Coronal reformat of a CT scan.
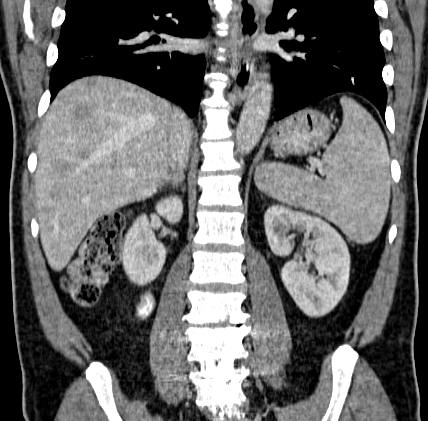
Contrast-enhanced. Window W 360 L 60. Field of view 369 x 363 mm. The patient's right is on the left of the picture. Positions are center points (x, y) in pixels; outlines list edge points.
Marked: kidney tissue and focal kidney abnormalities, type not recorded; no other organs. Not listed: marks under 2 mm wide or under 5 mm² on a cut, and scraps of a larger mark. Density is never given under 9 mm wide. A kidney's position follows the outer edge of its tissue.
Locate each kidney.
Right kidney tissue: in two parts, outline (140, 216) (146, 216) (149, 220) (149, 223) (155, 236) (165, 247) (166, 254) (163, 268) (151, 282) (145, 284) (132, 282) (127, 271) (125, 270) (122, 261) (122, 247) (124, 240) (127, 237) (131, 226) (136, 222) and outline (168, 197) (176, 197) (179, 199) (182, 207) (182, 216) (180, 217) (180, 219) (176, 223) (169, 223) (163, 218) (161, 218) (156, 209) (159, 202) (165, 200). Left kidney tissue: outline (270, 205) (282, 205) (292, 211) (302, 211) (326, 221) (334, 228) (347, 244) (349, 255) (351, 258) (351, 267) (346, 293) (338, 305) (325, 317) (319, 317) (317, 319) (313, 319) (305, 315) (291, 298) (281, 277) (283, 266) (289, 261) (297, 261) (303, 263) (308, 269) (309, 274) (314, 279) (317, 280) (319, 277) (322, 276) (315, 266) (310, 260) (316, 258) (314, 256) (315, 252) (311, 247) (306, 246) (304, 244) (306, 240) (315, 239) (309, 233) (292, 232) (291, 232) (295, 234) (295, 244) (290, 253) (286, 256) (277, 256) (274, 254) (268, 244) (264, 221) (265, 212).
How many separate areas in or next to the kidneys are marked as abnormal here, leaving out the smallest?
One.
Focal lesion of the left kidney, medial upper third, 7 mm, at center (276, 229).
No focal abnormality is marked in the right kidney on this image.